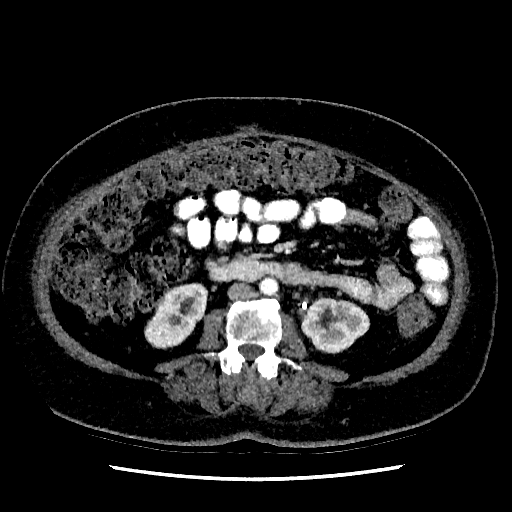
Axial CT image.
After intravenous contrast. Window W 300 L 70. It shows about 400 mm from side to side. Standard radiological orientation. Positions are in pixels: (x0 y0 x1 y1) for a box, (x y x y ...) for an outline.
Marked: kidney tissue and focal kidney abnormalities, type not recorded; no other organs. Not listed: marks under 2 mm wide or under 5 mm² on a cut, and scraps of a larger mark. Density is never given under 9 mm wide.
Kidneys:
Right kidney tissue: (144 282 209 350), cut through its lower pole. Left kidney (300 297 371 354); the slice crosses its lower pole.
No focal abnormality is marked in either kidney on this image.